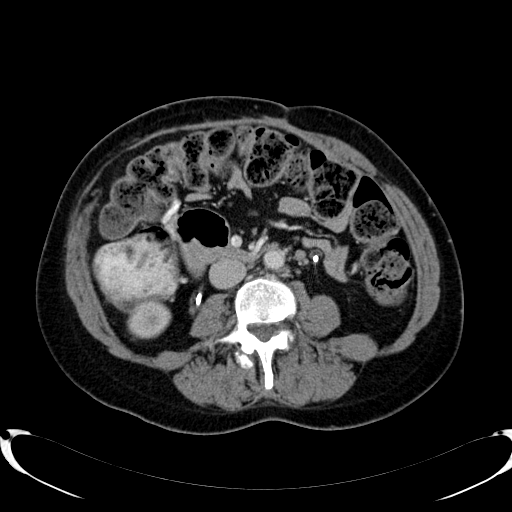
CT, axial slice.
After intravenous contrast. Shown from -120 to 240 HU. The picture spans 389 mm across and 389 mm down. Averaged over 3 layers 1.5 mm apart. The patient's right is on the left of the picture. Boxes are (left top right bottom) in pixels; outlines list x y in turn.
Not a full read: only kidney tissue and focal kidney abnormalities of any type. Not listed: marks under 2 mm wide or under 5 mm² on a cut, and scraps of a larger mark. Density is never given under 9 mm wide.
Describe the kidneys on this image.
Right kidney tissue: (127 300 173 339); the slice crosses its lower pole. The left kidney ends at about this level.
No focal abnormality is marked in the right kidney on this image.